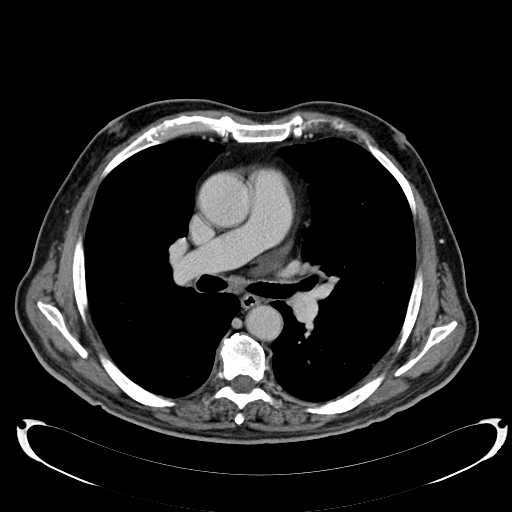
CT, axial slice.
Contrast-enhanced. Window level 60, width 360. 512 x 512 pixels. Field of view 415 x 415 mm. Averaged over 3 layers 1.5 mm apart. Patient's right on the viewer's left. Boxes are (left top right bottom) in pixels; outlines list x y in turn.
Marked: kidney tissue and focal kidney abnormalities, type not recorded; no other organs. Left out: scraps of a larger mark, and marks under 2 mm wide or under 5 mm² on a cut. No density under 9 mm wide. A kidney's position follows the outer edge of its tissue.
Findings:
The slice lies above the level of the kidneys, by about 18 cm; no kidney tissue is cut.